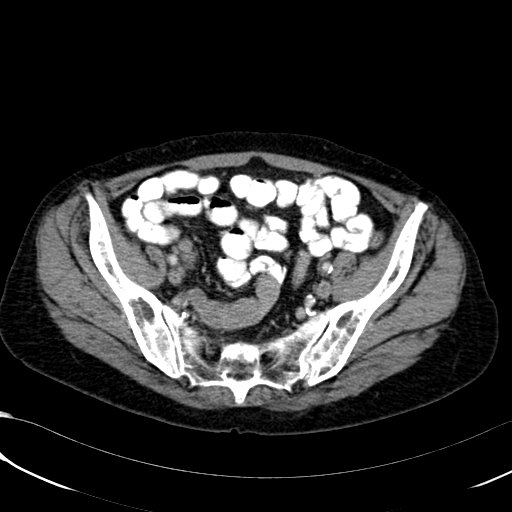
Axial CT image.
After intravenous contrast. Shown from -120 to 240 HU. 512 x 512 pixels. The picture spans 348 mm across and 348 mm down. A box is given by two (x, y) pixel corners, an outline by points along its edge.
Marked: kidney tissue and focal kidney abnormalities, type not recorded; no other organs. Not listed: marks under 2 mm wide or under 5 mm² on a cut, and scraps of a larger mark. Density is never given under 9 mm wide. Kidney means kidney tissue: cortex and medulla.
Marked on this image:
The slice lies below the level of the kidneys, by roughly 9 cm; no kidney tissue is cut.